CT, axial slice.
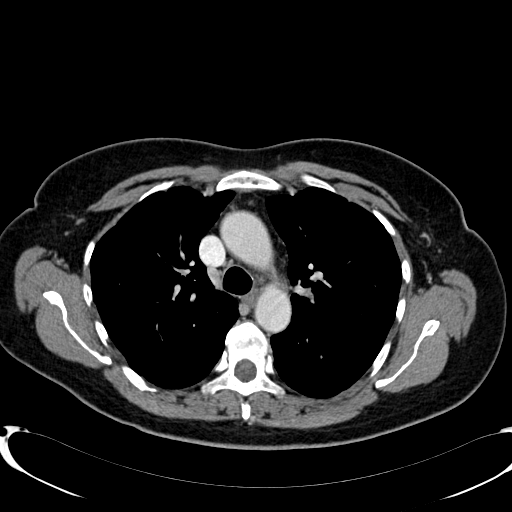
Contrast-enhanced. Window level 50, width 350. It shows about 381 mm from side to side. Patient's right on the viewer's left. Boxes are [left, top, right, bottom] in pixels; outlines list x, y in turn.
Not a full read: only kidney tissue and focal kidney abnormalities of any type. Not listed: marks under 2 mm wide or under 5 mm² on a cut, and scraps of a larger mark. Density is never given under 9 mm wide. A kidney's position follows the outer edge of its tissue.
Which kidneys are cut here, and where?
The slice lies above the level of the kidneys, by about 17 cm; no kidney tissue is cut.
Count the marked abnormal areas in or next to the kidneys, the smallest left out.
None.